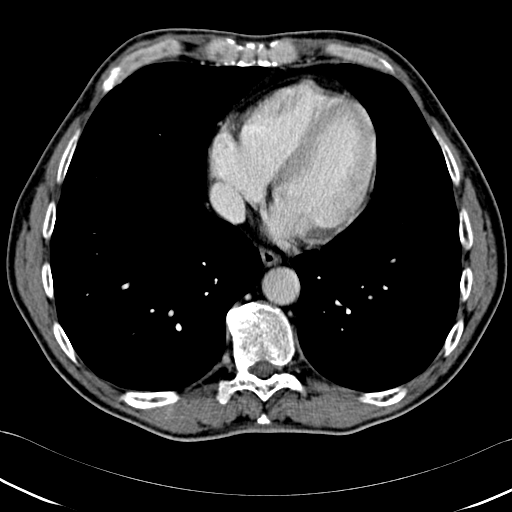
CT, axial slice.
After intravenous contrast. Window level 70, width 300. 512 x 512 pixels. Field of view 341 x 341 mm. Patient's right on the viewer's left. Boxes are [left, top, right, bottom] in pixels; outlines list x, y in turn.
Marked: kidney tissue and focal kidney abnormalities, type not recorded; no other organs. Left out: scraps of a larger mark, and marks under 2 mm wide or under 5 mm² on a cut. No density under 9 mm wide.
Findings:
The slice lies above the level of the kidneys, by roughly 6 cm; no kidney tissue is cut.